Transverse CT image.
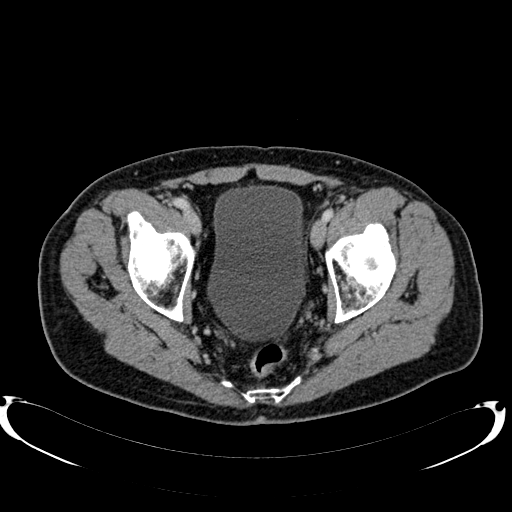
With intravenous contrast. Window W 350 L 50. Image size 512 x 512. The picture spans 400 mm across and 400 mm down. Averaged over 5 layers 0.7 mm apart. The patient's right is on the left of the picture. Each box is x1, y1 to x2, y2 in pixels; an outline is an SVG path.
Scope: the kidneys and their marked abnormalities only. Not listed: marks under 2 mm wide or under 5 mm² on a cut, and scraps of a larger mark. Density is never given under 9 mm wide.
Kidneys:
The slice lies below the level of the kidneys, by about 14 cm; no kidney tissue is cut.